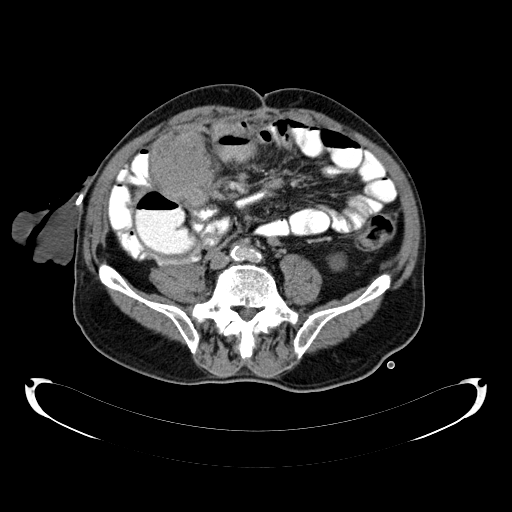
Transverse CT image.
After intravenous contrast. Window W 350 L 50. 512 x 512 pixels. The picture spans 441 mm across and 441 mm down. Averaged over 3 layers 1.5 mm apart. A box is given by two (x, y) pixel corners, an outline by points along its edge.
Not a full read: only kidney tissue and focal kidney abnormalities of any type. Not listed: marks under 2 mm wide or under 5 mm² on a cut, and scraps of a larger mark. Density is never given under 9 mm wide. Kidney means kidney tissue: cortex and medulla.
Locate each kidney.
No right kidney on this image. No left kidney tissue is outlined on this cut, only the focal abnormality.
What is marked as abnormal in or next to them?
- Focal abnormality of the left kidney, 21 by 17 mm, at (324, 252)-(349, 273); average density 10 HU.